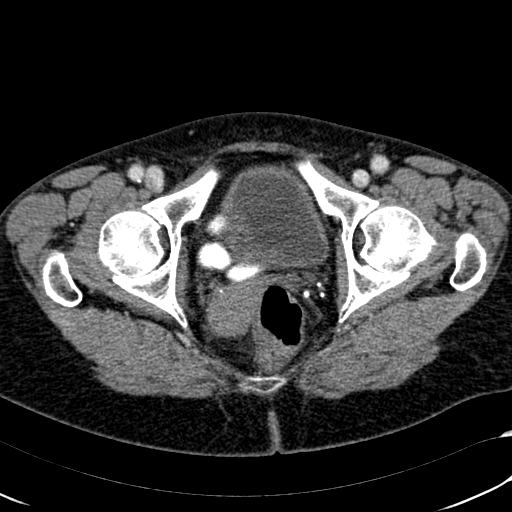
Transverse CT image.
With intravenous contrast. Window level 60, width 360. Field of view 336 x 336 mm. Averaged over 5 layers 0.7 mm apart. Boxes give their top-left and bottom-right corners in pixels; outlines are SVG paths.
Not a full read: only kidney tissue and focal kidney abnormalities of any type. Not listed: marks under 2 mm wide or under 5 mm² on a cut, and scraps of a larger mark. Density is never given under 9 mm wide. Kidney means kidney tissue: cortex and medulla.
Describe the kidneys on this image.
No kidney is on this slice, which lies about 16 cm below the level of the kidneys.